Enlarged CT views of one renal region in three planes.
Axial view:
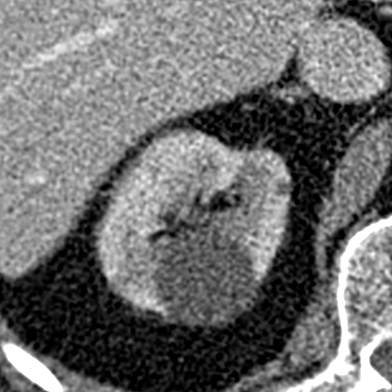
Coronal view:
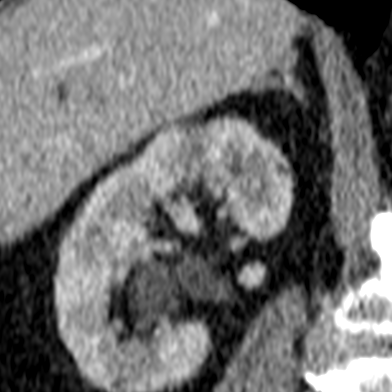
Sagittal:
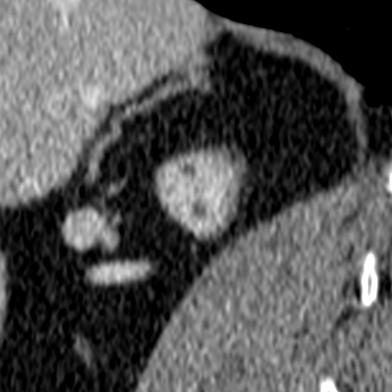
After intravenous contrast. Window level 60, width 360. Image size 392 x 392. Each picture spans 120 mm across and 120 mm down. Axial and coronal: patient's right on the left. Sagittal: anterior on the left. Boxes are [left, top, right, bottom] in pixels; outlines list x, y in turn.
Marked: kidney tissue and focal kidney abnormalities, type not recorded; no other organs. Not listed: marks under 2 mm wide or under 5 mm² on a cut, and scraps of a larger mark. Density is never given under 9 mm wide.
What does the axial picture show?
Right kidney tissue: outline [172, 133, 193, 133, 230, 151, 269, 153, 275, 156, 276, 160, 283, 164, 288, 175, 285, 181, 280, 181, 276, 185, 276, 190, 280, 194, 288, 195, 288, 214, 275, 255, 268, 262, 268, 267, 259, 280, 255, 280, 253, 277, 252, 261, 247, 251, 241, 245, 218, 232, 215, 227, 209, 227, 198, 231, 196, 229, 205, 217, 211, 214, 223, 214, 230, 209, 232, 207, 231, 197, 216, 194, 206, 199, 201, 199, 191, 204, 168, 222, 165, 222, 159, 228, 159, 233, 167, 239, 154, 256, 155, 265, 151, 272, 151, 286, 160, 309, 156, 312, 136, 303, 113, 282, 103, 262, 100, 238, 105, 225, 105, 213, 118, 184, 135, 165, 138, 157, 152, 143], cut through its upper third.
34 mm abnormality of the right kidney, posterior part, at [149, 225, 260, 328]; mean about 10 HU, near water density. Abnormality of the right kidney, medial part, 6 mm, at [274, 177, 295, 196].
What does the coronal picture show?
Right kidney tissue: outline [227, 118, 237, 118, 246, 122, 262, 134, 278, 150, 282, 162, 276, 170, 277, 173, 280, 177, 290, 179, 293, 184, 293, 201, 290, 212, 278, 230, 265, 238, 255, 237, 238, 225, 227, 199, 207, 189, 181, 189, 168, 197, 149, 215, 146, 227, 130, 259, 117, 265, 109, 277, 107, 311, 112, 316, 109, 321, 113, 324, 124, 326, 122, 337, 115, 342, 117, 343, 128, 343, 135, 339, 147, 338, 157, 330, 167, 329, 174, 324, 194, 324, 203, 333, 204, 358, 187, 376, 158, 391, 112, 391, 94, 382, 86, 375, 68, 343, 60, 333, 59, 323, 54, 311, 54, 283, 59, 269, 62, 243, 70, 227, 95, 190, 120, 167, 135, 158, 156, 135, 164, 130, 180, 125, 215, 123].
Abnormality of the right kidney, 16 mm, at [124, 263, 178, 313]. 5 mm abnormality of the right kidney, medial upper third, at [274, 162, 295, 180].
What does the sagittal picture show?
Right kidney tissue: [155, 153, 240, 239].
Right renal abnormality, at [180, 162, 196, 180]; under 5 mm on this cut. Abnormality of the right kidney, 5 mm, at [190, 200, 208, 219].
Axial [274, 177, 295, 196], coronal [274, 162, 295, 180] and sagittal [180, 162, 196, 180] show the same abnormality: right kidney, medial upper third, transverse 5 mm, AP 5 mm, craniocaudal 4 mm.